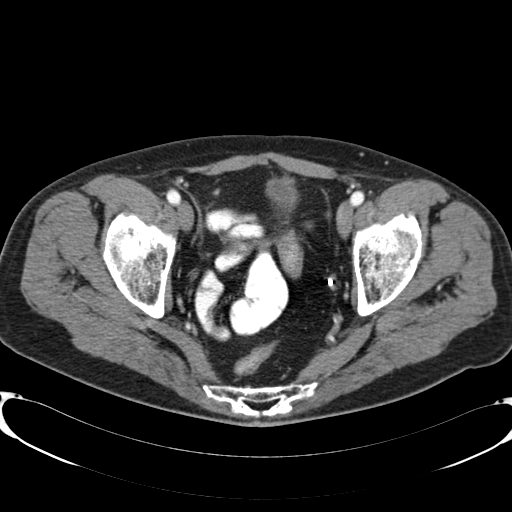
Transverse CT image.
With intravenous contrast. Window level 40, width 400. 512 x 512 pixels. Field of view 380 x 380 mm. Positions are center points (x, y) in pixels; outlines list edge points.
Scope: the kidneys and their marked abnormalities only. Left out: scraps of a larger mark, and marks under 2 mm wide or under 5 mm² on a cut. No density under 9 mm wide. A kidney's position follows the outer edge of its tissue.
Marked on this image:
No kidney is on this slice, which lies roughly 16 cm below the level of the kidneys.